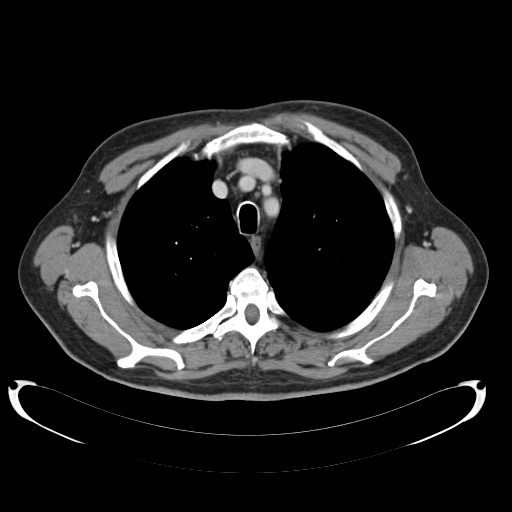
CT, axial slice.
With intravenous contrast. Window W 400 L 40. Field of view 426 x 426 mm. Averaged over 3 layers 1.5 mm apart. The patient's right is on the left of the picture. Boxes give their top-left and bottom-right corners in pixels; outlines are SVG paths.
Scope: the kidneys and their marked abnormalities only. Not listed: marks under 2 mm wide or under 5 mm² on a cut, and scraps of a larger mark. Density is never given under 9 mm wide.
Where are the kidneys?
The slice lies above the level of the kidneys, by roughly 22 cm; no kidney tissue is cut.
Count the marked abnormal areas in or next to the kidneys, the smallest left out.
None.